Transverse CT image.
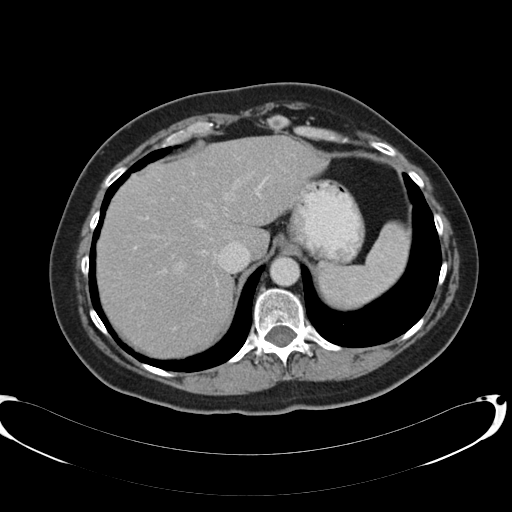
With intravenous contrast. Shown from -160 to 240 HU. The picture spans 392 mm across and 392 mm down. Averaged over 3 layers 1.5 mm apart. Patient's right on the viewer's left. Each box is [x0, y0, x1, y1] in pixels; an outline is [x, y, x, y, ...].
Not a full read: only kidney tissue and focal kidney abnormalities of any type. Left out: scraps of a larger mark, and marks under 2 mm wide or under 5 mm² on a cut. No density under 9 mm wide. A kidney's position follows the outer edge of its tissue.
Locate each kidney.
The slice lies above the level of the kidneys, by less than 3 cm; no kidney tissue is cut.
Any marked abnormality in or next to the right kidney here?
No.
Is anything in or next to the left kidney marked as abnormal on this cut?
No.